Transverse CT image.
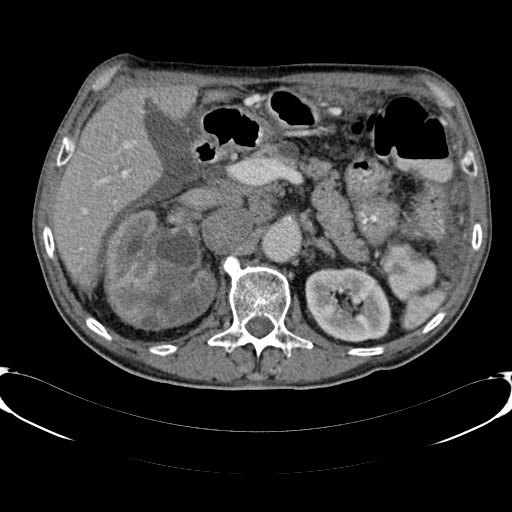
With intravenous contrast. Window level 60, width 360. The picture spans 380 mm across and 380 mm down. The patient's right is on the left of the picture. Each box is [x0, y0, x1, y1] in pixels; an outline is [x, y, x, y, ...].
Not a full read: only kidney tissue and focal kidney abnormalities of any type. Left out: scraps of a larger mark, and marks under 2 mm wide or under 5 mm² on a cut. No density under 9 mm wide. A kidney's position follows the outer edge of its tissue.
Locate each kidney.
Right kidney tissue: in two parts, outline [138, 211, 150, 211, 154, 213, 157, 221, 156, 231, 154, 233, 152, 241, 147, 247, 147, 250, 150, 255, 156, 256, 159, 259, 159, 269, 157, 271, 157, 274, 151, 277, 143, 288, 134, 293, 133, 301, 139, 314, 140, 321, 145, 326, 150, 328, 149, 330, 145, 330, 144, 328, 135, 328, 134, 324, 126, 321, 113, 308, 108, 299, 106, 276, 103, 268, 104, 251, 108, 245, 109, 238, 124, 219] and outline [198, 261, 202, 261, 209, 266, 214, 276, 214, 282, 212, 283, 210, 277, 207, 274, 191, 272, 192, 270, 191, 269, 193, 265]. Left kidney tissue: outline [345, 268, 354, 268, 366, 272, 376, 280, 375, 284, 377, 286, 380, 286, 384, 292, 391, 312, 391, 324, 390, 323, 388, 326, 386, 335, 381, 339, 366, 340, 361, 342, 343, 341, 325, 333, 314, 321, 308, 307, 306, 295, 306, 282, 308, 278, 317, 271, 337, 270].
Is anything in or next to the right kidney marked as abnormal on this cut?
Yes. 62 by 44 mm abnormality of the right kidney, posteromedial part, outline [190, 272, 208, 274, 210, 276, 215, 290, 215, 295, 207, 309, 201, 315, 190, 322, 178, 327, 173, 327, 167, 330, 155, 330, 144, 326, 140, 322, 139, 315, 133, 304, 134, 292, 142, 288, 147, 283, 150, 277, 158, 273, 183, 274]; average density 35 HU.
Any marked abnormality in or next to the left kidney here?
Yes. Left renal abnormality, at [374, 281, 380, 287]; smaller than 5 mm in this plane.